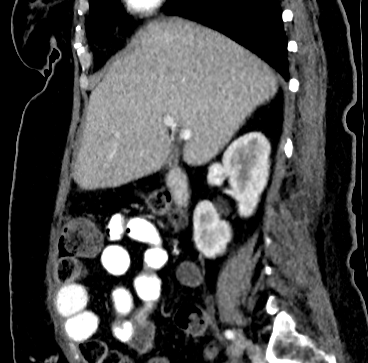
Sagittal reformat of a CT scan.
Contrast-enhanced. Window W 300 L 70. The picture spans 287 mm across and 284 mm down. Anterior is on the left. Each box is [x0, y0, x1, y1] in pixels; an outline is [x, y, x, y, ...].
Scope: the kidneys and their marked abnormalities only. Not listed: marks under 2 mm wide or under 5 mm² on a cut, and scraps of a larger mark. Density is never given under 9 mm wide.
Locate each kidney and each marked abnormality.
Right kidney tissue: in two parts, outline [202, 201, 210, 201, 214, 204, 218, 215, 229, 224, 231, 230, 229, 242, 226, 245, 224, 251, 214, 258, 204, 257, 199, 253, 194, 241, 195, 208] and outline [250, 131, 259, 131, 266, 137, 270, 144, 270, 163, 267, 183, 258, 200, 257, 205, 252, 214, 249, 216, 243, 216, 239, 211, 238, 204, 227, 192, 230, 184, 228, 179, 223, 173, 222, 158, 227, 148, 235, 140, 247, 134].
No focal abnormality is marked in the right kidney on this image.